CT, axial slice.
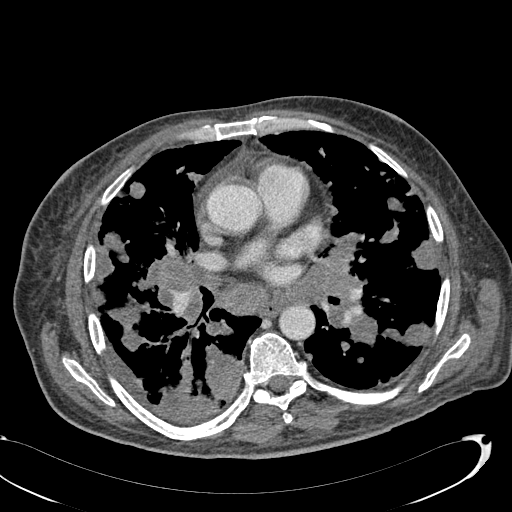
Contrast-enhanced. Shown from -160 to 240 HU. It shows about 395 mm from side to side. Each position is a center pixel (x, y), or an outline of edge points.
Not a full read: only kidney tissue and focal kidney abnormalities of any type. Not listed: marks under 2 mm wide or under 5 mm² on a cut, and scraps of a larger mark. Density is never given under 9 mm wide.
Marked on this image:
No kidney is on this slice, which lies about 12 cm above the level of the kidneys.